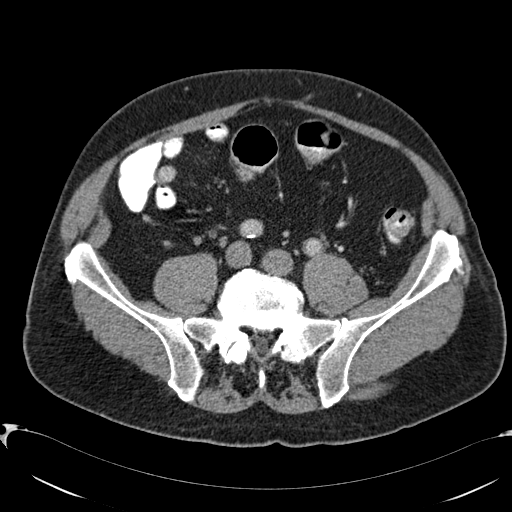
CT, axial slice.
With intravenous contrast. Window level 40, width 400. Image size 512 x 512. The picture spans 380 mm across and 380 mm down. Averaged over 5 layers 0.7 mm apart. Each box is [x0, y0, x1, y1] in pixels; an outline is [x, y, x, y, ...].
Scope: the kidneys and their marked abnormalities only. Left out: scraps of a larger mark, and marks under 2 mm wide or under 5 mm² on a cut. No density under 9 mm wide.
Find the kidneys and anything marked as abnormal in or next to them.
This slice is roughly 7 cm below the level of the kidney and shows no kidney.